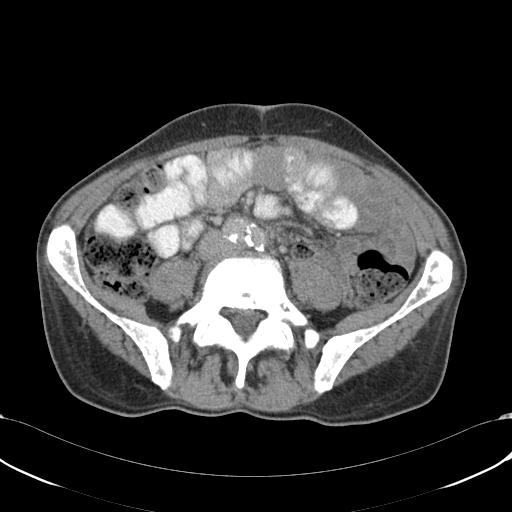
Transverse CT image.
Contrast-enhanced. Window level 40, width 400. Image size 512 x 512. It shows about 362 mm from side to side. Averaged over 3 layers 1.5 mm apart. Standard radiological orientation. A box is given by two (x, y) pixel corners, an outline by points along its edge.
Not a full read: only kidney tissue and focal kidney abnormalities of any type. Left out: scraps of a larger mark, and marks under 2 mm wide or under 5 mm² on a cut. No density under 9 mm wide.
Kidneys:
This slice is about 3 cm below the level of the kidneys and shows no kidney.